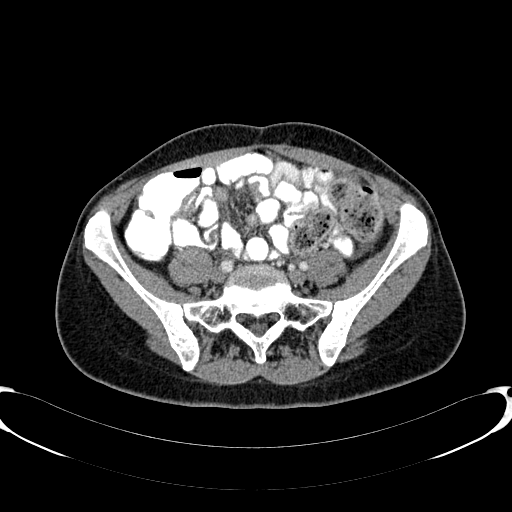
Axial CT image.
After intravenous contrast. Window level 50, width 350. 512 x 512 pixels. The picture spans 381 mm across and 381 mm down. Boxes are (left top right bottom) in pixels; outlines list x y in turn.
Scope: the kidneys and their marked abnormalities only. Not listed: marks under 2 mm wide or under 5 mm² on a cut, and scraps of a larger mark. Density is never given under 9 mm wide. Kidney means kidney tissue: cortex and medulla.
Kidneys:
This slice is roughly 5 cm below the level of the kidneys and shows no kidney.